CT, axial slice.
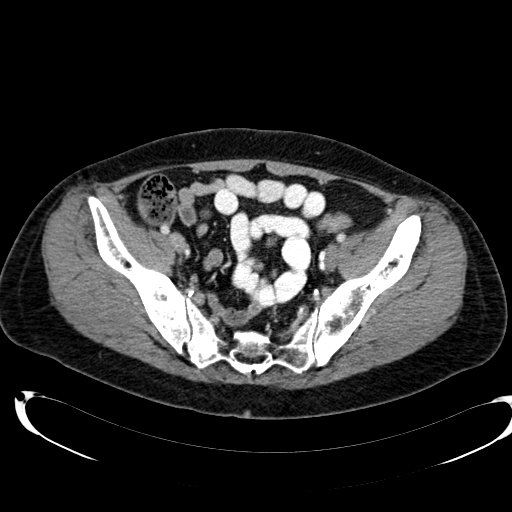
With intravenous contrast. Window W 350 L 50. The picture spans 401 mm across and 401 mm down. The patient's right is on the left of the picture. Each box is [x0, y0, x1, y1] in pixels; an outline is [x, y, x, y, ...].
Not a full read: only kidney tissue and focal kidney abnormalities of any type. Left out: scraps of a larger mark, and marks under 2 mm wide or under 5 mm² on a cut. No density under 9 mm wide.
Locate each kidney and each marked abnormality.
This slice is about 7 cm below the level of the kidneys and shows no kidney.